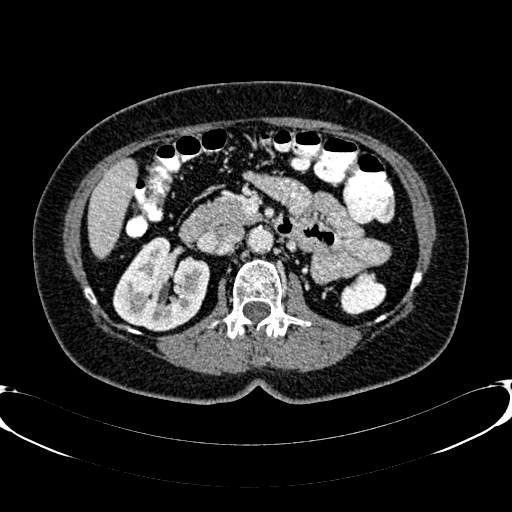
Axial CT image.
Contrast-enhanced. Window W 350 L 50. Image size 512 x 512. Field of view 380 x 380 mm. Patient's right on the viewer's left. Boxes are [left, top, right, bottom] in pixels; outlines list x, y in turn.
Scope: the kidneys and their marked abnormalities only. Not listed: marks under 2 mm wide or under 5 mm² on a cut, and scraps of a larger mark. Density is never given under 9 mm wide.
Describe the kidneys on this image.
Right kidney [111, 235, 212, 333]. The left renal fossa holds no kidney.
No focal abnormality is marked in the right kidney on this image.